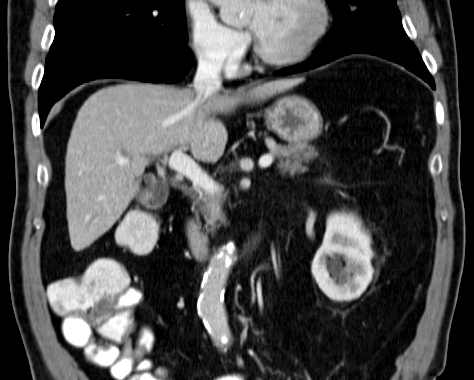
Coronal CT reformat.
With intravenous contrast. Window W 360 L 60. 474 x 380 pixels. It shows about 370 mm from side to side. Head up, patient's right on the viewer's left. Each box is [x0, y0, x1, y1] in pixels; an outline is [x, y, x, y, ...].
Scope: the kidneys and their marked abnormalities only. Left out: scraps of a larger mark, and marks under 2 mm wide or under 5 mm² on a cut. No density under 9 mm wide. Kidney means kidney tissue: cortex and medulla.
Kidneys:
No right kidney on this image. The left renal parenchyma is at [309, 211, 375, 304].